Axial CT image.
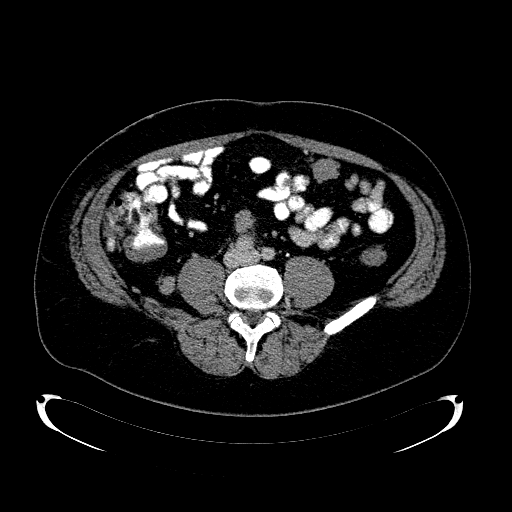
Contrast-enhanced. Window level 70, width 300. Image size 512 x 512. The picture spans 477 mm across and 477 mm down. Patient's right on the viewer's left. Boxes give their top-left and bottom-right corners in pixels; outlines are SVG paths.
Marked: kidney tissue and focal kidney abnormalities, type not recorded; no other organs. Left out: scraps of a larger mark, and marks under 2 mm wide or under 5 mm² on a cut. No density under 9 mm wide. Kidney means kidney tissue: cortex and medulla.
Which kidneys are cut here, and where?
The slice lies below the level of the kidneys, by roughly 5 cm; no kidney tissue is cut.
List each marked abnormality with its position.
None.